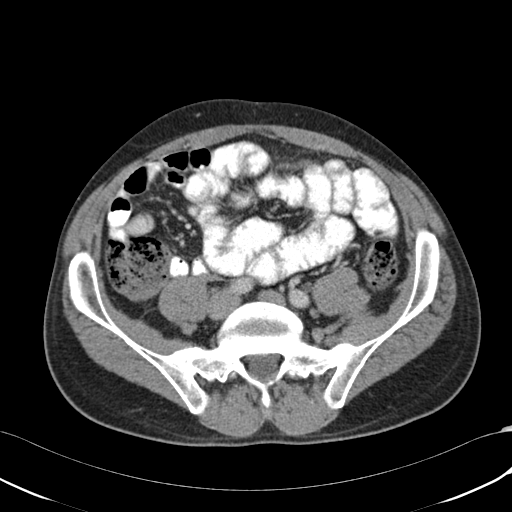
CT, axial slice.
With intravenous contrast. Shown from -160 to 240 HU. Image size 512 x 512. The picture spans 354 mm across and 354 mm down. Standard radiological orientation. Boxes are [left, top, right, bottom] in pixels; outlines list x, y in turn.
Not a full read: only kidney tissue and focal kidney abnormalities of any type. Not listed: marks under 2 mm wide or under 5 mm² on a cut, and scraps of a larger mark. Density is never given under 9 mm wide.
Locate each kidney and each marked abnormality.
This slice is about 5 cm below the level of the kidneys and shows no kidney.